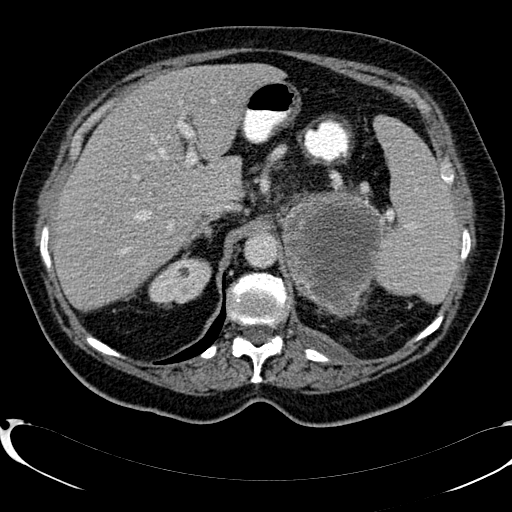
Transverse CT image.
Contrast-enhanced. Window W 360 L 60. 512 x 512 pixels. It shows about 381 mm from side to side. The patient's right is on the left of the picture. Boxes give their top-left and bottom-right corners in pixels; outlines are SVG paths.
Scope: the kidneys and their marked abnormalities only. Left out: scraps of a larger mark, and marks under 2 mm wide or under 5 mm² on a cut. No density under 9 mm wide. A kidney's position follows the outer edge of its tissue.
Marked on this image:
Right kidney tissue: x1=147 y1=256 x2=213 y2=306, at the level of its upper pole. No left kidney tissue is outlined on this cut, only the mass.
The right kidney has a lesion of 1.0 x 0.9 cm, at x1=178 y1=266 x2=193 y2=279; mean about 15 HU, lower than the kidney tissue beside it (about 120 HU). Mass next to the left kidney, 9.0 x 7.5 cm, outline M324 192L343 193L367 202L377 211L383 223V236L380 243V248L374 262L371 277L361 296L355 304L343 312L324 309L314 302L309 293L298 281L289 265L285 243L286 220L288 212L291 207L303 198L316 193Z; more likely arising from the adrenal gland than from the kidney; attenuation near 35 HU.
Summary: one marked lesion and a mass next to the left kidney.